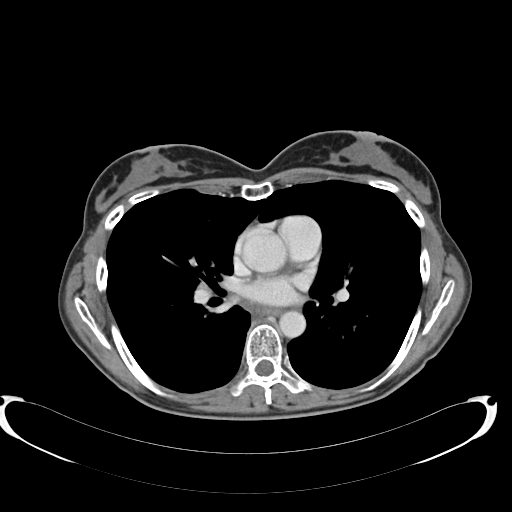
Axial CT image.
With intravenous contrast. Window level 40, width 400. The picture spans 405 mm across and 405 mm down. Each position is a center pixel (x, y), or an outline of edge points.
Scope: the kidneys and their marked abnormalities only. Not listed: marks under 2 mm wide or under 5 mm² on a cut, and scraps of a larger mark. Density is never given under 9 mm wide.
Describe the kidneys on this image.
The slice lies above the level of the kidney, by roughly 13 cm; no kidney tissue is cut.